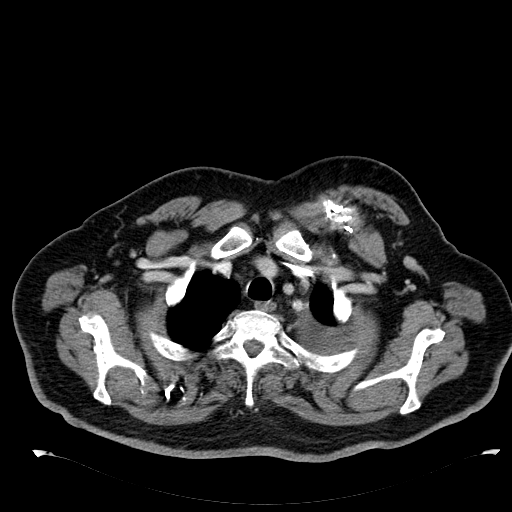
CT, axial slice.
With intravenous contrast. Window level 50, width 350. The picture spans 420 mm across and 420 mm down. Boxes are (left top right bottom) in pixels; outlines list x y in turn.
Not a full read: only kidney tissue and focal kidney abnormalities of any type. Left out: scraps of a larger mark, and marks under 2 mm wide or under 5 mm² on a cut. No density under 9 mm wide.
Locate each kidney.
The slice lies above the level of the kidneys, by roughly 24 cm; no kidney tissue is cut.
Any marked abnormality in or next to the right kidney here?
No.
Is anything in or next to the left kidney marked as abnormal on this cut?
No.